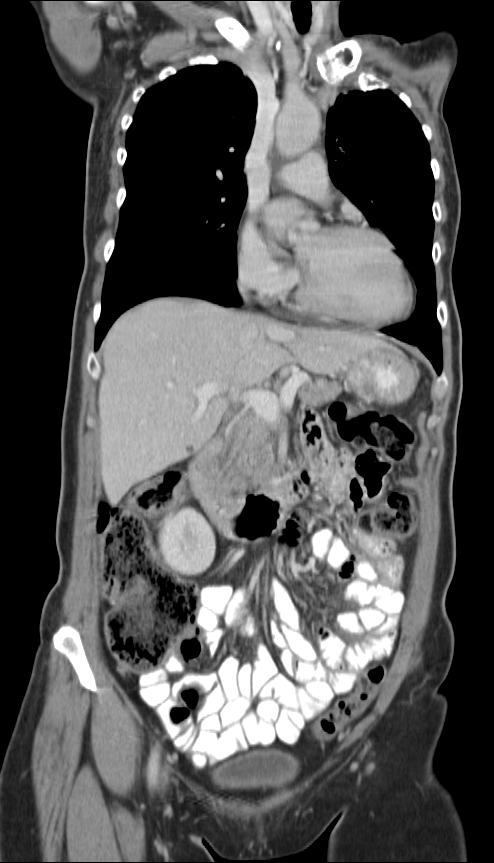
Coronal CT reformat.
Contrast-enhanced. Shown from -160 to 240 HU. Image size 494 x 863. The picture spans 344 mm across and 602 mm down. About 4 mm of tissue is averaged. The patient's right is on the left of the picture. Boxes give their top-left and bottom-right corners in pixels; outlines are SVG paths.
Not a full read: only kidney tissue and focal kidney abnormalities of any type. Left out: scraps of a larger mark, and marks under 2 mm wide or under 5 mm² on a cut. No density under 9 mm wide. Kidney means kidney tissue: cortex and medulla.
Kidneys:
Right kidney tissue: outline M183 508L194 509L201 514L213 529L216 540L214 560L211 562L205 571L195 576H187L169 567L163 558L161 546L159 543V535L161 532L163 521L166 517L178 513Z. The left kidney is not seen on this cut.
The right kidney shows no marked abnormality here.